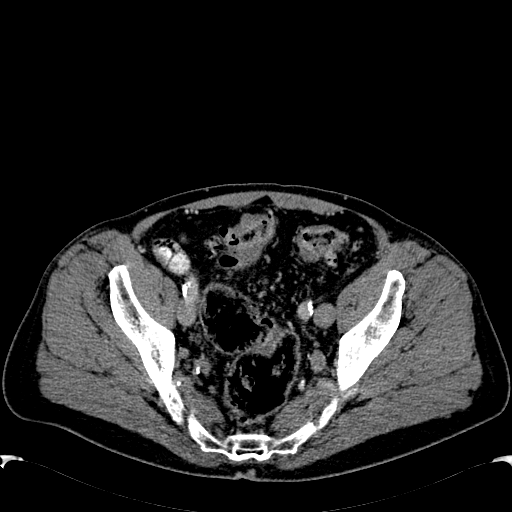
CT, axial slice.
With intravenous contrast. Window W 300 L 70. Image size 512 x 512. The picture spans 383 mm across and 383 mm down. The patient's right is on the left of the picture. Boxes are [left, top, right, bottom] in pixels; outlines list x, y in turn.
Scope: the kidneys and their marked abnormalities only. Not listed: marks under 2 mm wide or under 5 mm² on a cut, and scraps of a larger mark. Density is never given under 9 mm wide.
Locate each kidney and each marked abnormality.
The slice lies below the level of the kidneys, by roughly 12 cm; no kidney tissue is cut.